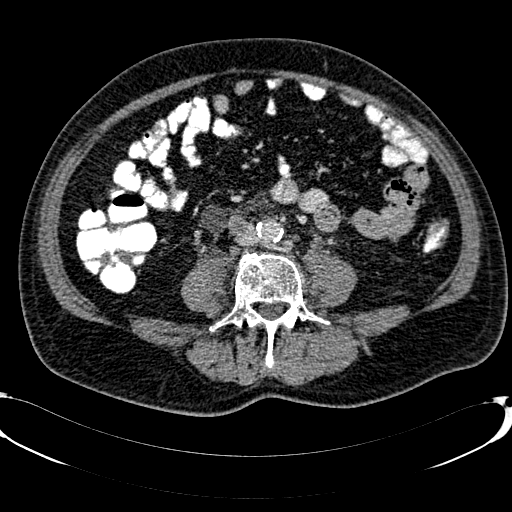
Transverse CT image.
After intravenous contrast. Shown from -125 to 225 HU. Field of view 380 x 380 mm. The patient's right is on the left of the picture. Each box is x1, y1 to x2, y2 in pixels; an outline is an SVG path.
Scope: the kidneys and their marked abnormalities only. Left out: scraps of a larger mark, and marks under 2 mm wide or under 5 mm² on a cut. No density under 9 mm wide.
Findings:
No kidney is on this slice, which lies less than 3 cm below the level of the kidneys.